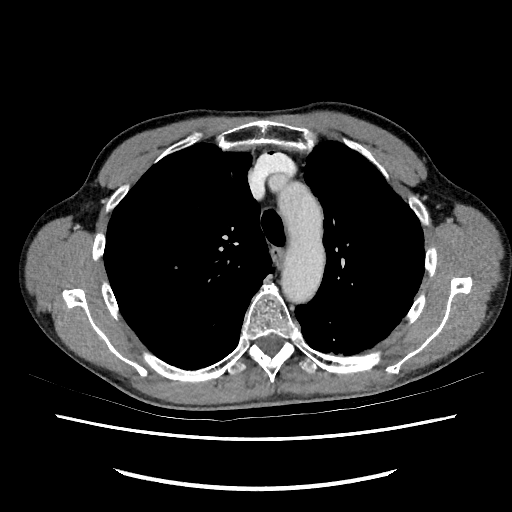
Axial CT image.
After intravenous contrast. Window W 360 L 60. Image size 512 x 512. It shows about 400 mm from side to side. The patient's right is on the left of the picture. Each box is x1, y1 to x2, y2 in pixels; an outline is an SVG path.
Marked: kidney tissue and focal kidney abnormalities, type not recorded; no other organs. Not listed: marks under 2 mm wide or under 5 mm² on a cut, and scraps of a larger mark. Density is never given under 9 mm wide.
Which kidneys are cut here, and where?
No kidney is on this slice, which lies about 19 cm above the level of the kidneys.
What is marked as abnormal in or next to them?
None.